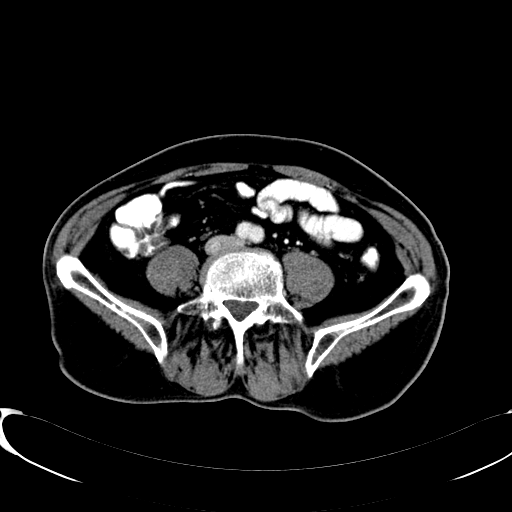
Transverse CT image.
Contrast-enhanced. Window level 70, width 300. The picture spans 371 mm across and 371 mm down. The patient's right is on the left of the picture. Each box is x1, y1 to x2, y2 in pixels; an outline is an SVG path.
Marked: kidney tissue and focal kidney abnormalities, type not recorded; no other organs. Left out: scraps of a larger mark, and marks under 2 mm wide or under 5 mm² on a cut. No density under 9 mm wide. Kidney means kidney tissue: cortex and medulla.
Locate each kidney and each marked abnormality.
The slice lies below the level of the kidneys, by about 6 cm; no kidney tissue is cut.